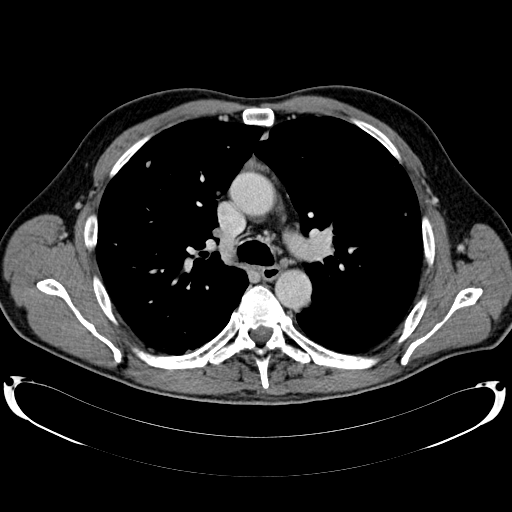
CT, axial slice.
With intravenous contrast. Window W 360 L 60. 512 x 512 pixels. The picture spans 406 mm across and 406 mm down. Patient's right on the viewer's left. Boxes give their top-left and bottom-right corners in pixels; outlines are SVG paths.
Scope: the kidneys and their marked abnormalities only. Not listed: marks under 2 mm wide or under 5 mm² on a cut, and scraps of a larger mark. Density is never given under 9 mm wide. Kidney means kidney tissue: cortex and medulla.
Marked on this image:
No kidney is on this slice, which lies roughly 19 cm above the level of the kidneys.